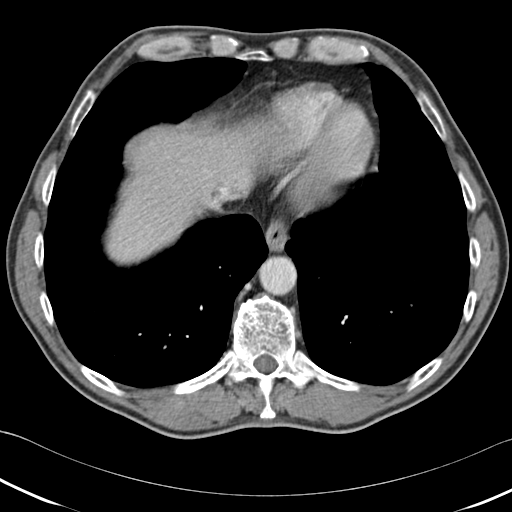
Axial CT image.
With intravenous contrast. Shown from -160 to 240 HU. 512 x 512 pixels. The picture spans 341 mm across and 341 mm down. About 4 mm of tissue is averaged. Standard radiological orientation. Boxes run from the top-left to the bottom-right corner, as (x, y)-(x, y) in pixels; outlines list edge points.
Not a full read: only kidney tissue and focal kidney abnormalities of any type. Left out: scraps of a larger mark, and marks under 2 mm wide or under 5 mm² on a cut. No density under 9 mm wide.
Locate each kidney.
The slice lies above the level of the kidneys, by roughly 4 cm; no kidney tissue is cut.
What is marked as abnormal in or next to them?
None.